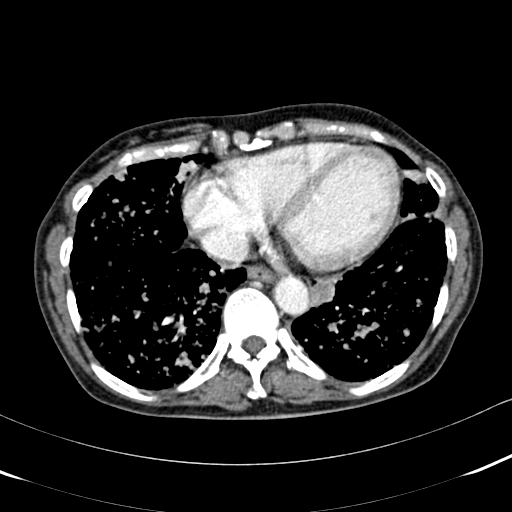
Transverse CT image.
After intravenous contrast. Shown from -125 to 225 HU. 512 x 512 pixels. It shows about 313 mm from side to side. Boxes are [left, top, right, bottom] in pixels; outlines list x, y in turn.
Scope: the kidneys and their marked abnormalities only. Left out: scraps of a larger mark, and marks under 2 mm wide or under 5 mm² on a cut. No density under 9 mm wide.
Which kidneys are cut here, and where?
No kidney is on this slice, which lies roughly 5 cm above the level of the kidneys.
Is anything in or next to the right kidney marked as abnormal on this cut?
No.
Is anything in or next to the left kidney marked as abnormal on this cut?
No.